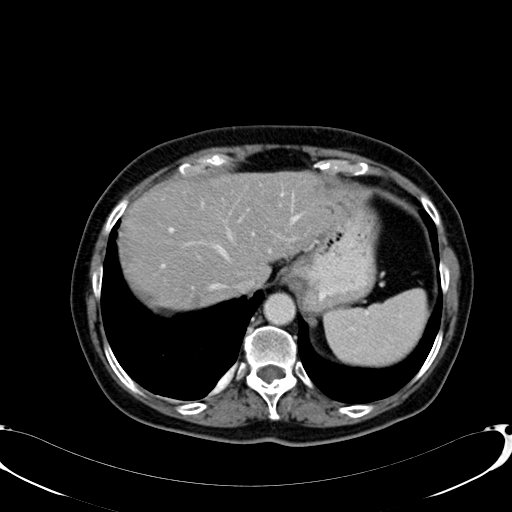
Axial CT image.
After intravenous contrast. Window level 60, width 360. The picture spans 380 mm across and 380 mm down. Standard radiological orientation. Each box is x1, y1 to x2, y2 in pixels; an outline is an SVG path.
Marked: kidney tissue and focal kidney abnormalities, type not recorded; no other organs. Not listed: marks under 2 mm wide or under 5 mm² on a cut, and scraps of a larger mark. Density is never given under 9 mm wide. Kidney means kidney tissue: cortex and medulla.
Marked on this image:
This slice is about 3 cm above the level of the kidneys and shows no kidney.